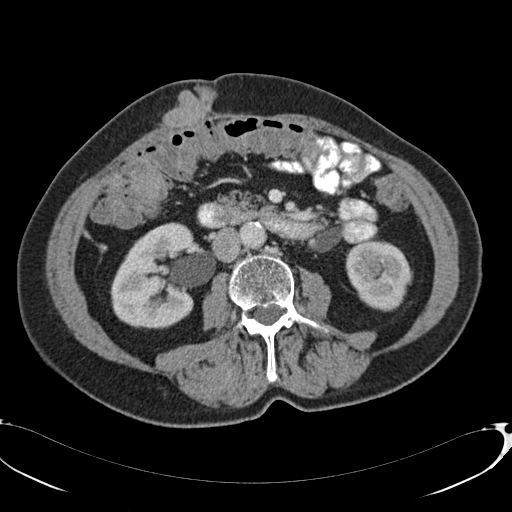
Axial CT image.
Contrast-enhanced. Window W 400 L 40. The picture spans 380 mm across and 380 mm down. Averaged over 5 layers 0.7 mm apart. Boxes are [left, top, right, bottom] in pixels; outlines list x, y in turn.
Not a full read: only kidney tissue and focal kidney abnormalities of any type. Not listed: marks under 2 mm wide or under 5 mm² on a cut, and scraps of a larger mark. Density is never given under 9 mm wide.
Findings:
Right kidney tissue: [110, 221, 195, 331]. Left kidney tissue: [344, 240, 414, 312]; the slice crosses its lower pole.
No focal abnormality is marked in either kidney on this image.